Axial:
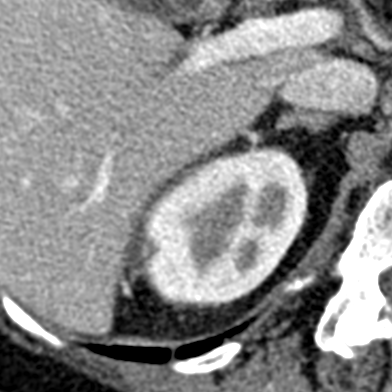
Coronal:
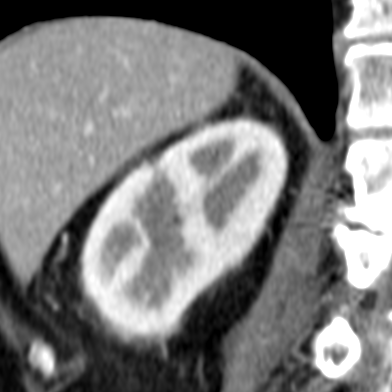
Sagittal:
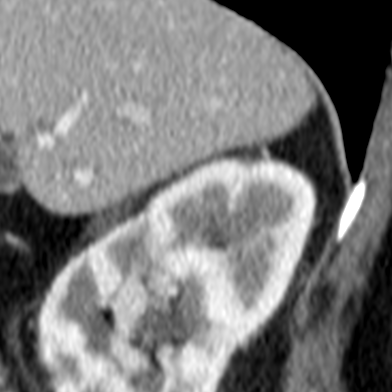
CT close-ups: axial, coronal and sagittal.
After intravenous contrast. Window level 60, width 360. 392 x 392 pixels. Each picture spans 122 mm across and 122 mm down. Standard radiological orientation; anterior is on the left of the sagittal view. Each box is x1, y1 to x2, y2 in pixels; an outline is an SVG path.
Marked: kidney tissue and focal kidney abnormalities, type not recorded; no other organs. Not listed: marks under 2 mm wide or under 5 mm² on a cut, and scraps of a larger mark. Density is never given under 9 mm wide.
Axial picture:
Right kidney tissue: x1=139 y1=142 x2=312 y2=308, cut through its upper pole.
- Abnormality of the right kidney, lateral part, 10 mm, outline M149 232L150 239L153 240L160 249L158 255H156L148 263L141 265L137 261V251L139 249V245L141 243V239L143 237V235Z.
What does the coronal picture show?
Right kidney tissue: x1=80 y1=113 x2=290 y2=344.
8 mm abnormality of the right kidney, lateral upper pole, at x1=137 y1=153 x2=165 y2=171.
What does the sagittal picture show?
Right kidney x1=35 y1=155 x2=319 y2=391 (cut off by the picture's edge).
The right kidney has an abnormality of 7 mm, upper pole, at x1=235 y1=153 x2=263 y2=170.
Axial x1=135 y1=230 x2=162 y2=267, coronal x1=137 y1=153 x2=165 y2=171 and sagittal x1=235 y1=153 x2=263 y2=170 show the same abnormality: right kidney, lateral upper pole, 7 mm wide, 10 mm deep and 4 mm tall on these cuts.